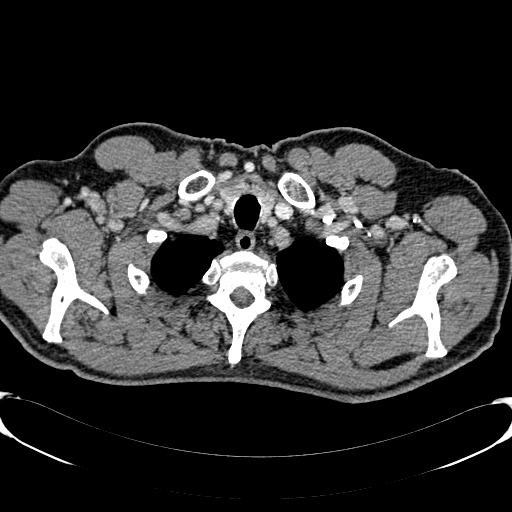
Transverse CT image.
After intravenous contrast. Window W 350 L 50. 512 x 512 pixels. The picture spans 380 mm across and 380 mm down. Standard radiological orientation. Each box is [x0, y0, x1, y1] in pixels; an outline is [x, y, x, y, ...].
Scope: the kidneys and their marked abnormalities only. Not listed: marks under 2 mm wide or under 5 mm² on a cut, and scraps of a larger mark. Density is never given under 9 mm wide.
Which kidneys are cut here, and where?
This slice is about 27 cm above the level of the kidneys and shows no kidney.
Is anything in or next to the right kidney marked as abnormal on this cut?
No.
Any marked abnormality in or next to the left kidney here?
No.